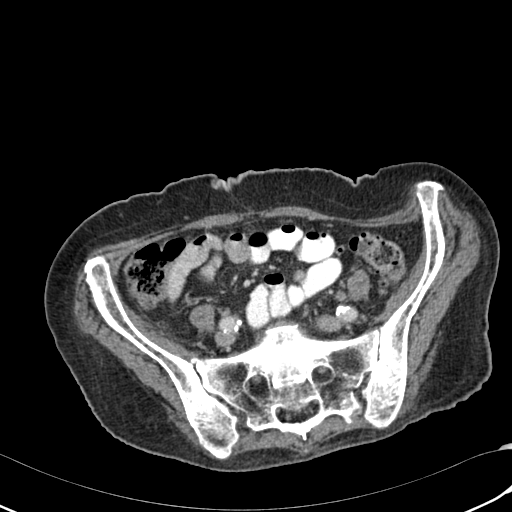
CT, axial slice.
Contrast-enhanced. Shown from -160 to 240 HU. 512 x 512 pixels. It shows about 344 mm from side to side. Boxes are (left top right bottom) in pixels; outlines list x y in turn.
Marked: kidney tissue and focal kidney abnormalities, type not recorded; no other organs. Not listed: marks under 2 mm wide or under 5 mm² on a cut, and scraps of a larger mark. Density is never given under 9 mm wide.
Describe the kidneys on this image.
The slice lies below the level of the kidneys, by about 6 cm; no kidney tissue is cut.